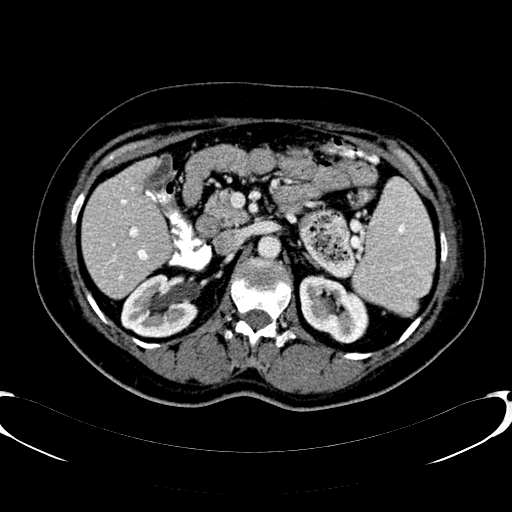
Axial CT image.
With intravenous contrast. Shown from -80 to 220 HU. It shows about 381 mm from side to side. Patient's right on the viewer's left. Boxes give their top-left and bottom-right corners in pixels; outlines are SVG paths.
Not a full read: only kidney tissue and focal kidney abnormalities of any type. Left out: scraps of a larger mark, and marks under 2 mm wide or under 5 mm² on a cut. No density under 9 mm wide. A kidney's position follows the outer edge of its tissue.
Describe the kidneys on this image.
Right kidney tissue: outline M161 275H165L167 278V294L157 292L152 296L149 304L150 314L152 316H164L173 304L188 303L196 307L197 316L189 326L181 330L177 334L168 337L141 336L132 329L125 328L122 325V306L131 294L143 282L155 276Z. Left kidney tissue: outline M306 277H316L335 281L341 284L346 289L347 292L354 294L360 299L365 306L368 315V325L365 332L358 340L352 343H342L333 339L329 333L321 332L311 326L304 317L300 298V286L302 281Z, at the level of its upper pole.
No focal abnormality is marked in either kidney on this image.